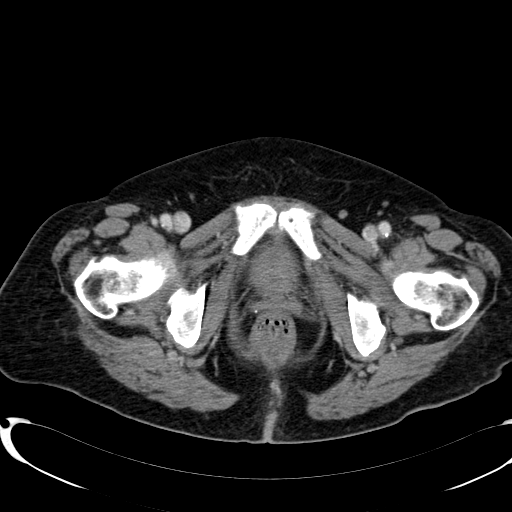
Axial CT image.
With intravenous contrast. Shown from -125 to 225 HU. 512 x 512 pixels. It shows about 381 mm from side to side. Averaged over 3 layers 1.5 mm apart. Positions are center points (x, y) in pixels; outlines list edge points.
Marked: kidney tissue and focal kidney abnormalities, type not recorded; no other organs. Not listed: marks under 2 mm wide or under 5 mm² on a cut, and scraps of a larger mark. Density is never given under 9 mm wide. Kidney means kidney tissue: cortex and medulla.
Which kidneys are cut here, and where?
The slice lies below the level of the kidneys, by roughly 18 cm; no kidney tissue is cut.
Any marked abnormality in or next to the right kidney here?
No.
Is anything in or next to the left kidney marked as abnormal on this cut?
No.